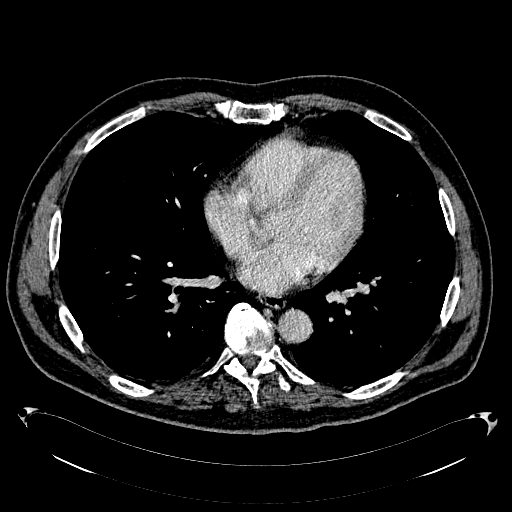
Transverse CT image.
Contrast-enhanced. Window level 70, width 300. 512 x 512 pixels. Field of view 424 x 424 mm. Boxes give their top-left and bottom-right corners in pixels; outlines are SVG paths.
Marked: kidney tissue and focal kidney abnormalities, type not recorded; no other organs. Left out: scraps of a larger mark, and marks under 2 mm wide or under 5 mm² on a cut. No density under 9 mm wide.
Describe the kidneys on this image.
The slice lies above the level of the kidney, by roughly 10 cm; no kidney tissue is cut.